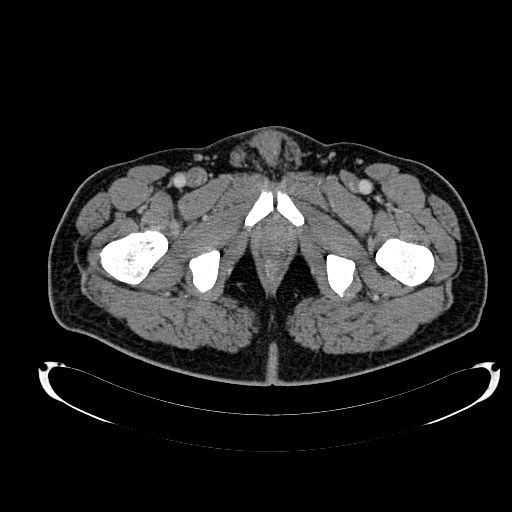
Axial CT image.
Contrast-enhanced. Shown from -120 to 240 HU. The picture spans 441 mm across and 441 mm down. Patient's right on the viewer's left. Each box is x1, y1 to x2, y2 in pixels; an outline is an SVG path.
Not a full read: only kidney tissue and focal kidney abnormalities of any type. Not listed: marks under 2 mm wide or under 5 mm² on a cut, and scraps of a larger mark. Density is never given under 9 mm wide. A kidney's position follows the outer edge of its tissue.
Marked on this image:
No kidney is on this slice, which lies roughly 20 cm below the level of the kidneys.